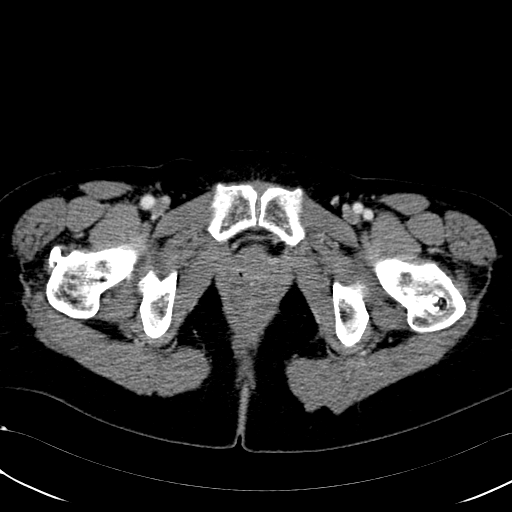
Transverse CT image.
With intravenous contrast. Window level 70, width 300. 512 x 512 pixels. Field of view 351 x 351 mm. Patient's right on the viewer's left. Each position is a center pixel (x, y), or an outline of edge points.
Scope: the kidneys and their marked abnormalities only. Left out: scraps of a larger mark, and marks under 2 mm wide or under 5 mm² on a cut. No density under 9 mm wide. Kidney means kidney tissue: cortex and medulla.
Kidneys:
This slice is roughly 20 cm below the level of the kidneys and shows no kidney.